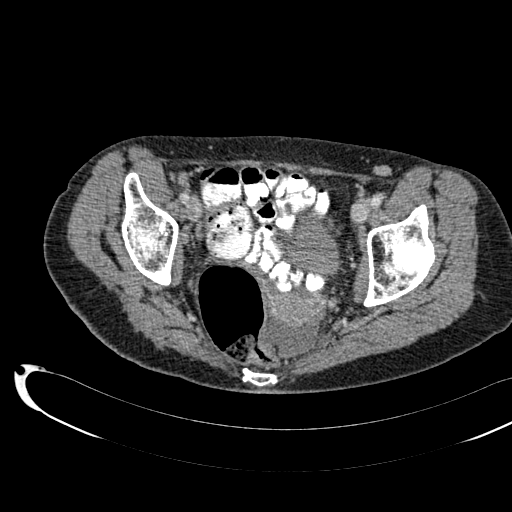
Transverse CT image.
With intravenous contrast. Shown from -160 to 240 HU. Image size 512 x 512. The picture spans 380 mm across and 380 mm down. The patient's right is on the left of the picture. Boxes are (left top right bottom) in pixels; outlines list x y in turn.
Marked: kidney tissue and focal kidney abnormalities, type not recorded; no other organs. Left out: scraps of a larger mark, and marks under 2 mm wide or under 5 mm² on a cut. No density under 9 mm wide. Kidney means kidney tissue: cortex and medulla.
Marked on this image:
No kidney is on this slice, which lies about 17 cm below the level of the kidneys.